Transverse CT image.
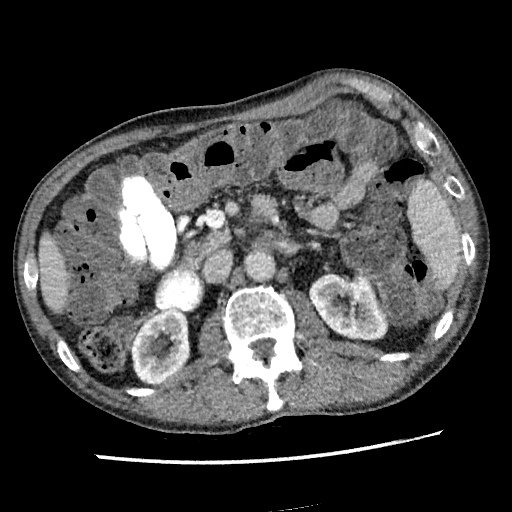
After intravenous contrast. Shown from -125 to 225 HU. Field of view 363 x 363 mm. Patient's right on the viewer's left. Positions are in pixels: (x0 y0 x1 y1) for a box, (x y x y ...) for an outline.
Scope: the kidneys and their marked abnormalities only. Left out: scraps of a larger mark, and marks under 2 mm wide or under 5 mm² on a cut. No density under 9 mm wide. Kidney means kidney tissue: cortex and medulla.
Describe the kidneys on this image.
The right renal parenchyma is at (130 308 190 386); the slice crosses its lower pole. Left kidney tissue: (307 270 390 342), cut through its upper pole.
Focal lesion of the right kidney, 18 mm, outline (155 338 165 339 169 343 168 347 169 348 167 353 167 356 165 358 158 359 155 357 146 355 147 346); average density 15 HU, hypodense to the adjacent parenchyma (105 HU).
No focal abnormality is marked in the left kidney on this image.